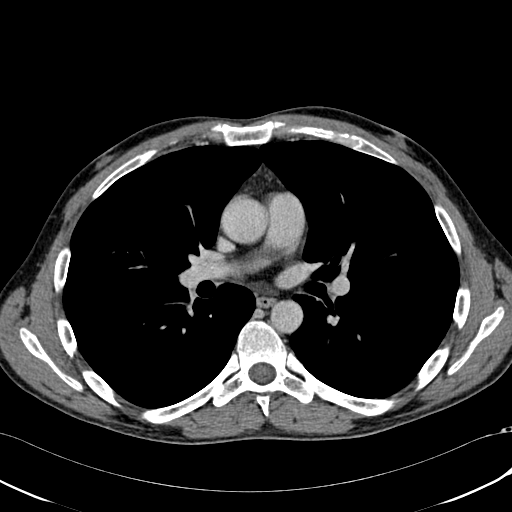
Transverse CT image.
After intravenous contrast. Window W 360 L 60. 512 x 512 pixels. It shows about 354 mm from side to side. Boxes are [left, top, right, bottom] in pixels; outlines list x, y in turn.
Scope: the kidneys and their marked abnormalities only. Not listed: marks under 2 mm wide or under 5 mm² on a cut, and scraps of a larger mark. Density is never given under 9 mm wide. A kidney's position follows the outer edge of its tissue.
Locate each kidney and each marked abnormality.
No kidney is on this slice, which lies roughly 16 cm above the level of the kidneys.